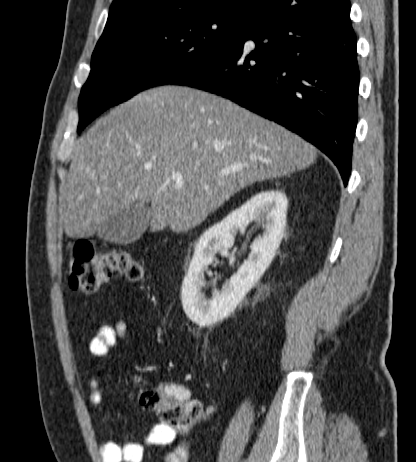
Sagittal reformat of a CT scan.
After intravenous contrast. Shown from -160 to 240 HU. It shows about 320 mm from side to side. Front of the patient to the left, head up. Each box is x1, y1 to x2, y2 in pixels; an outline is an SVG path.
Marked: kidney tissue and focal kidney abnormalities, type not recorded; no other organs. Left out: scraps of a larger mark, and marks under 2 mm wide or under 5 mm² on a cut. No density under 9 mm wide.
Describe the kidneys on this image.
Right kidney tissue: x1=180 y1=187 x2=290 y2=328.
No focal abnormality is recorded in the right kidney on this cut.